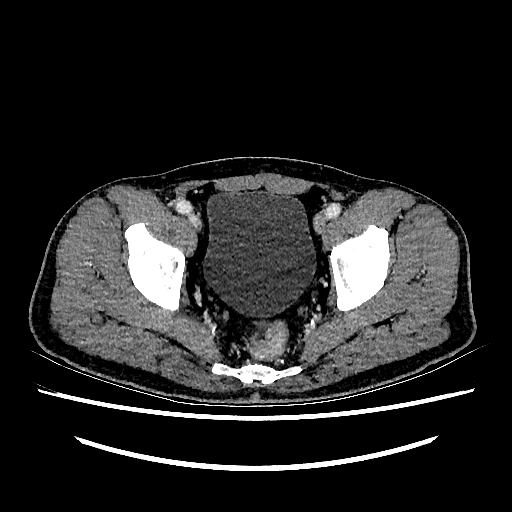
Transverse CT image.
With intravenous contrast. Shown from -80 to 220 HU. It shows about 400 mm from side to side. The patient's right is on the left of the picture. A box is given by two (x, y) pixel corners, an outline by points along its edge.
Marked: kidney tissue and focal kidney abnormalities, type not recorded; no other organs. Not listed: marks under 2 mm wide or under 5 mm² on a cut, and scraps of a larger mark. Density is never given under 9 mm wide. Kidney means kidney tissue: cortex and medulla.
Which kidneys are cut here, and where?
No kidney is on this slice, which lies about 14 cm below the level of the kidneys.
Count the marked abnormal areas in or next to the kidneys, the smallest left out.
None.